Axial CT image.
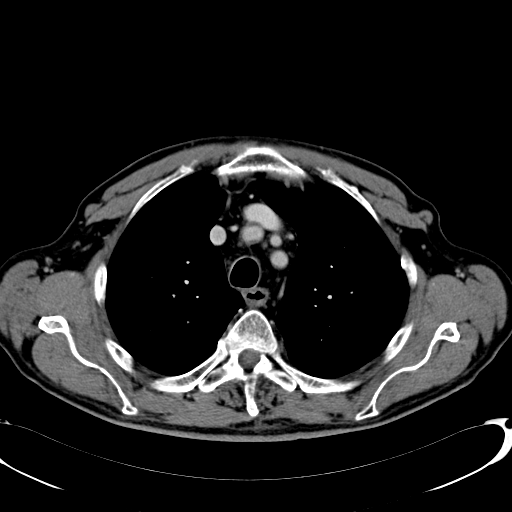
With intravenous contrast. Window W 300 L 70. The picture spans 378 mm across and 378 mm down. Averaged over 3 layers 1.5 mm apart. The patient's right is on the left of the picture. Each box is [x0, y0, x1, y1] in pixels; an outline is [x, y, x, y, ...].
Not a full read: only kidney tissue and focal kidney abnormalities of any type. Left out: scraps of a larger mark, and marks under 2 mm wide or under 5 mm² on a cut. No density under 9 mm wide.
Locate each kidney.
The slice lies above the level of the kidneys, by roughly 25 cm; no kidney tissue is cut.
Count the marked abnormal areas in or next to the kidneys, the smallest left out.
None.